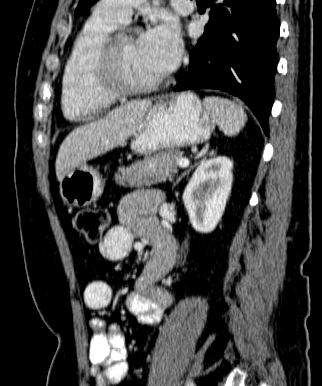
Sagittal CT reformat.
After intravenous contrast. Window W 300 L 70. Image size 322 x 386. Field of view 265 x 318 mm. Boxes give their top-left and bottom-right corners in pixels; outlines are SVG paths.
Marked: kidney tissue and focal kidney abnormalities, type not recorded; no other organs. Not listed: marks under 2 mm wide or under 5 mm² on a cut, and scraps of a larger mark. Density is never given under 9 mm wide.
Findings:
Left kidney tissue: outline M215 157H229L233 161V186L226 209L223 213L220 222L218 223L215 229L210 233H197L193 229L191 222L189 220L187 208L183 200V193L199 164L204 160H208L210 158Z.
No focal abnormality is marked in the left kidney on this image.